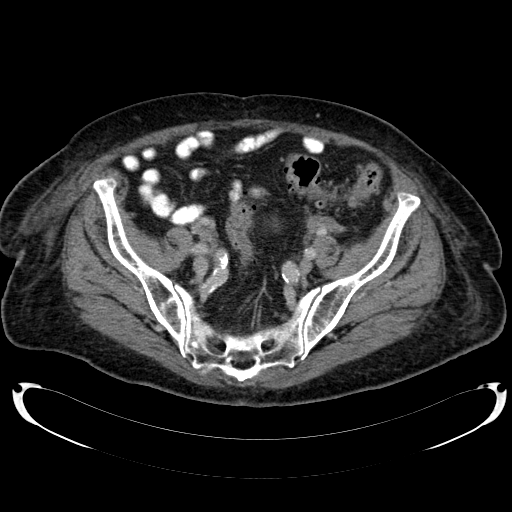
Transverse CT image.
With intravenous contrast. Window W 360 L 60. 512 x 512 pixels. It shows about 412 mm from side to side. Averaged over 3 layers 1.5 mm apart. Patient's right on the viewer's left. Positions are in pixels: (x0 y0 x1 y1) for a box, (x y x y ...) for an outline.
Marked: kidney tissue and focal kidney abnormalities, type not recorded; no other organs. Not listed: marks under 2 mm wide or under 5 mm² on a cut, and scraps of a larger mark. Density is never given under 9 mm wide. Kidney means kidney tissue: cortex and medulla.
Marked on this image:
The slice lies below the level of the kidneys, by roughly 9 cm; no kidney tissue is cut.